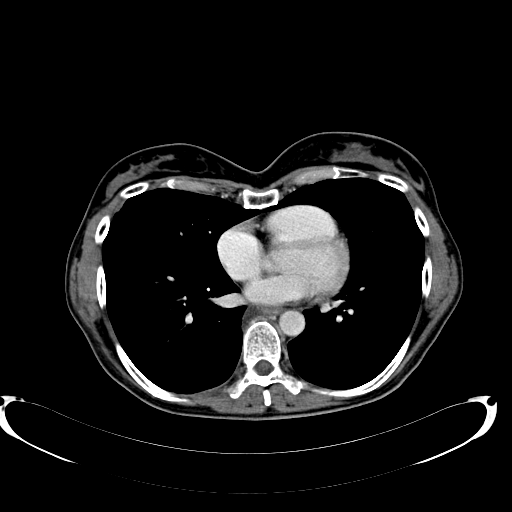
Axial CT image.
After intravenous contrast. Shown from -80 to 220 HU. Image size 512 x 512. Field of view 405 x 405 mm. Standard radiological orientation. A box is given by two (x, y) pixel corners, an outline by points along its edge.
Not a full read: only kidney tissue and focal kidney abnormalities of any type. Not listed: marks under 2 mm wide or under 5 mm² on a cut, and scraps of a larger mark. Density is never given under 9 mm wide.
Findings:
The slice lies above the level of the kidney, by about 11 cm; no kidney tissue is cut.